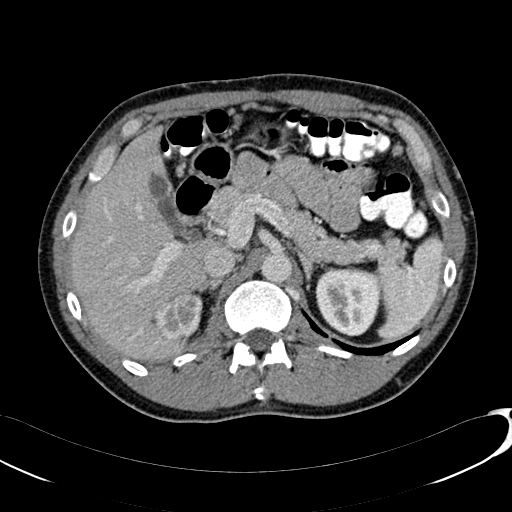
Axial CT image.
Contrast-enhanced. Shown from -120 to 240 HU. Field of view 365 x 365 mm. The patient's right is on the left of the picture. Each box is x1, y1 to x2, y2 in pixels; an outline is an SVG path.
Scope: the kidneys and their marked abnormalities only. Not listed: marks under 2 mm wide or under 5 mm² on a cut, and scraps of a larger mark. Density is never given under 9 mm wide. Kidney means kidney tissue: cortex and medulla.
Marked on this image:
The right renal parenchyma is at x1=155 y1=292 x2=204 y2=341, at the level of its upper pole. Left kidney x1=315 y1=269 x2=384 y2=337; the slice crosses its upper pole.
No focal abnormality is recorded in either kidney on this cut.